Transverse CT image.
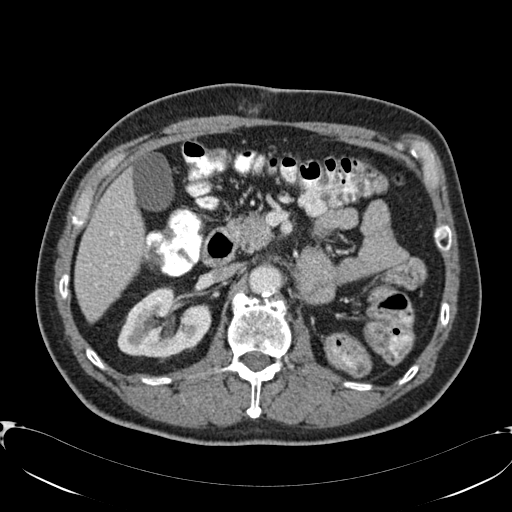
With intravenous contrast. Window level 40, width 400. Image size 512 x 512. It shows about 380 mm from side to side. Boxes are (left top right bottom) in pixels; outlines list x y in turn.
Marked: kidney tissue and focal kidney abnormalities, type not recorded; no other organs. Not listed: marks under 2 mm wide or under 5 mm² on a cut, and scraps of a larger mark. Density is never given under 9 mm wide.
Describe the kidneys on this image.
Right kidney tissue: (117 287 211 358). The left kidney is absent.
The right kidney shows no marked lesion here.